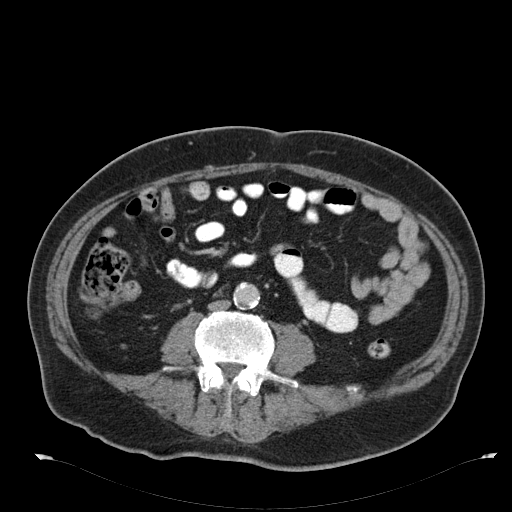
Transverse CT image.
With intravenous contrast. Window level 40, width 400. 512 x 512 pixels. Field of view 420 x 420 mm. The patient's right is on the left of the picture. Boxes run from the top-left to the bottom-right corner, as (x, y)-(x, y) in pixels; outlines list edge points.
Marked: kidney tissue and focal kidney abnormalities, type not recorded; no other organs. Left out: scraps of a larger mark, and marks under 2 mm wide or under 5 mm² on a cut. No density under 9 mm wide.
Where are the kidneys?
No kidney is on this slice, which lies roughly 3 cm below the level of the kidneys.
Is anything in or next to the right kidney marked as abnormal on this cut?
No.
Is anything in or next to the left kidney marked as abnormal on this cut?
No.